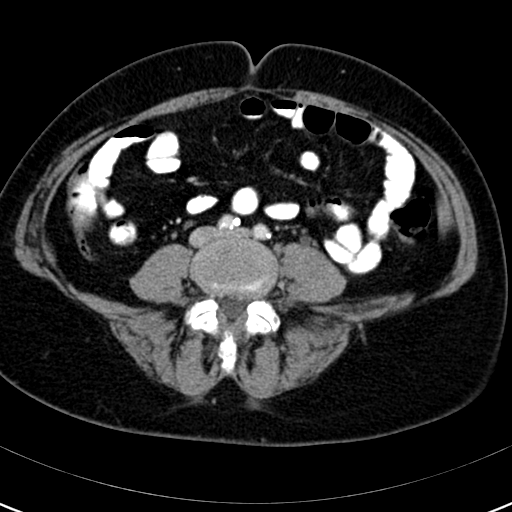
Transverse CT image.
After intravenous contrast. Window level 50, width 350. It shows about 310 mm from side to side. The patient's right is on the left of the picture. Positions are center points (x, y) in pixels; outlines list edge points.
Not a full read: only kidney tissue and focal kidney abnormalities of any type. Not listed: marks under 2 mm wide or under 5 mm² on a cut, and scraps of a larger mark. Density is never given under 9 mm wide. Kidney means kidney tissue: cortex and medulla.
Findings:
No kidney is on this slice, which lies roughly 5 cm below the level of the kidneys.